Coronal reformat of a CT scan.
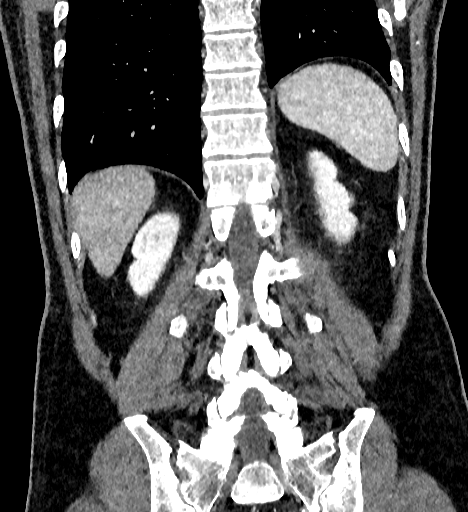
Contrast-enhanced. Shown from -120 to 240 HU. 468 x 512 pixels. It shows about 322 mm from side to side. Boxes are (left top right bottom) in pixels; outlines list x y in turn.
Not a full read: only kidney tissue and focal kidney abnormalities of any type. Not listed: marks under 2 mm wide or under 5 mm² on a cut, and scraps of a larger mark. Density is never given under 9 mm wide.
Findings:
The right renal parenchyma is at (125 210 181 299). Left kidney (306 149 359 247).
No focal abnormality is marked in either kidney on this image.